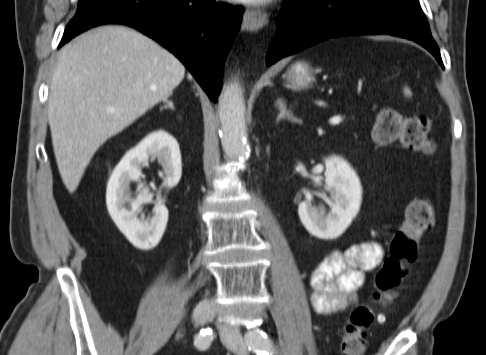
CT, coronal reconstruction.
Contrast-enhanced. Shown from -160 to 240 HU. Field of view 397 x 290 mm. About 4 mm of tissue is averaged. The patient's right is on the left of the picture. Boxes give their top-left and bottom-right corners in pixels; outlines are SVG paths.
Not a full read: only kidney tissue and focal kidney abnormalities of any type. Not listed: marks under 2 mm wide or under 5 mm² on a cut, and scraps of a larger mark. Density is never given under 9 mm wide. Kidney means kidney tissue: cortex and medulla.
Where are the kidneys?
Right kidney x1=104 y1=128 x2=184 y2=252. Left kidney x1=296 y1=154 x2=364 y2=243.
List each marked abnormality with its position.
- 0.8 x 0.7 cm focal lesion of the right kidney, at x1=122 y1=200 x2=133 y2=212.
No focal abnormality is marked in the left kidney on this image.